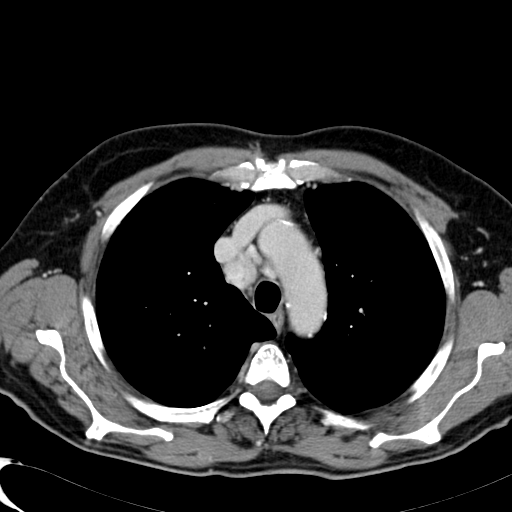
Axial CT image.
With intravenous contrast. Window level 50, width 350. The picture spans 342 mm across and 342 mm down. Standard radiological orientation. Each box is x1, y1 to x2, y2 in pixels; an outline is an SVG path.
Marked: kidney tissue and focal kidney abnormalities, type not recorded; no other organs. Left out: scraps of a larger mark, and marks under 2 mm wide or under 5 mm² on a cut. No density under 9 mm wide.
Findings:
No kidney is on this slice, which lies about 21 cm above the level of the kidneys.